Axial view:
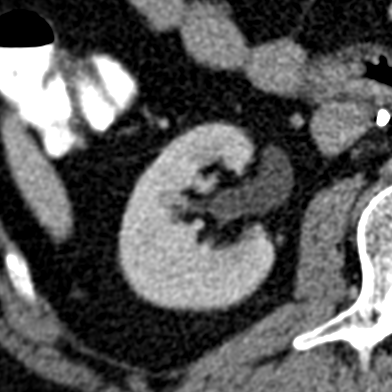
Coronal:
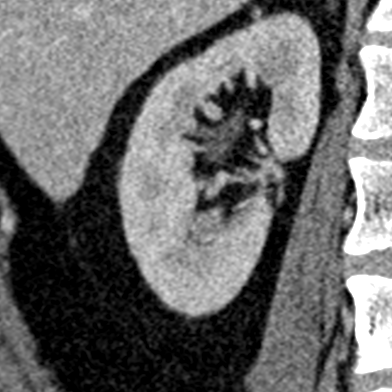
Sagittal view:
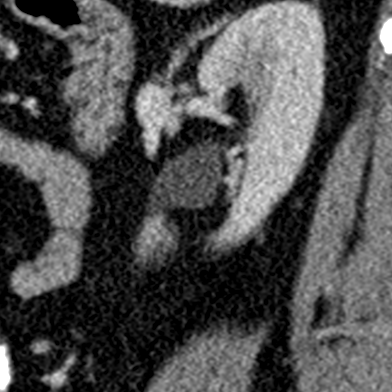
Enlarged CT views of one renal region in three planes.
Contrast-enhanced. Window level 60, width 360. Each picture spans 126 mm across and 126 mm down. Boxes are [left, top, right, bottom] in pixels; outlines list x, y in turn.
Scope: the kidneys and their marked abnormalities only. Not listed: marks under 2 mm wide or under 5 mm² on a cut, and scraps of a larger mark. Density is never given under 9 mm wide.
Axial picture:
Right kidney tissue: outline [220, 125, 232, 127, 244, 132, 250, 144, 250, 159, 236, 170, 222, 161, 213, 161, 202, 166, 197, 179, 181, 194, 181, 201, 177, 212, 182, 223, 197, 228, 197, 236, 200, 243, 209, 243, 214, 248, 224, 247, 226, 244, 240, 241, 249, 231, 255, 228, 263, 229, 263, 233, 271, 246, 270, 264, 265, 279, 260, 282, 256, 286, 255, 291, 246, 296, 243, 301, 230, 306, 219, 308, 176, 308, 150, 302, 135, 290, 130, 281, 130, 277, 125, 273, 122, 262, 122, 222, 125, 216, 125, 210, 129, 207, 135, 185, 141, 181, 142, 176, 149, 166, 156, 161, 159, 154, 172, 142, 185, 136, 191, 129], at the level of its interpolar region.
No abnormality is recorded in the right kidney on this cut.
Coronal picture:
Right kidney tissue: outline [280, 15, 298, 16, 310, 26, 319, 43, 319, 121, 315, 125, 310, 144, 299, 156, 286, 160, 278, 158, 269, 139, 271, 99, 268, 90, 259, 84, 249, 84, 242, 74, 237, 75, 228, 84, 219, 88, 204, 106, 194, 112, 192, 117, 193, 127, 189, 135, 189, 141, 192, 146, 190, 177, 198, 193, 197, 210, 202, 213, 219, 210, 225, 218, 227, 218, 248, 197, 262, 192, 265, 196, 267, 207, 267, 221, 263, 245, 258, 252, 254, 265, 242, 289, 220, 311, 205, 317, 189, 317, 171, 308, 157, 294, 148, 283, 132, 251, 122, 216, 122, 199, 120, 195, 122, 162, 129, 149, 135, 123, 143, 109, 146, 99, 169, 71, 179, 64, 200, 55, 216, 42, 252, 25, 256, 21].
No abnormality is recorded in the right kidney on this cut.
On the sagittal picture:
Right kidney tissue: in two parts, [137, 215, 174, 259] and outline [275, 1, 307, 3, 311, 5, 316, 12, 322, 31, 325, 54, 325, 69, 319, 114, 306, 160, 292, 185, 266, 212, 260, 222, 251, 231, 237, 238, 226, 238, 224, 231, 229, 223, 232, 209, 242, 184, 243, 167, 248, 156, 247, 131, 251, 116, 257, 107, 257, 101, 238, 86, 232, 87, 222, 96, 210, 94, 201, 83, 201, 69, 207, 52, 225, 32, 232, 21, 255, 7].
No focal abnormality is marked in the right kidney on this image.